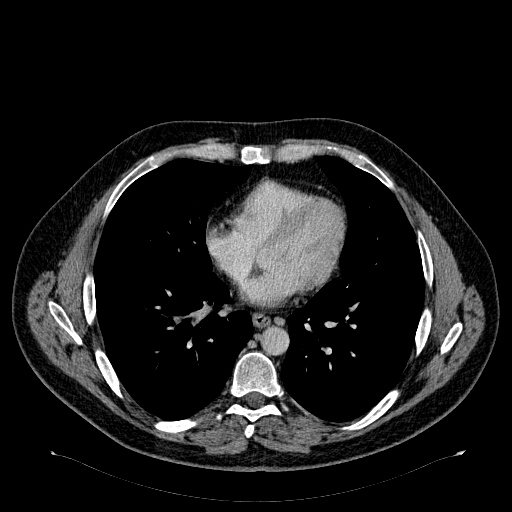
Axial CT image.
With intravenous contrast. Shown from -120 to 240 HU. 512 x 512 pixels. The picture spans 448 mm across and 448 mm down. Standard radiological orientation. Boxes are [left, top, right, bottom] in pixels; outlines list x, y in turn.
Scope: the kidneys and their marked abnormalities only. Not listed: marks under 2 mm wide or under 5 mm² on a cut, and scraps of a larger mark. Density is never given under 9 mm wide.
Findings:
No kidney is on this slice, which lies roughly 11 cm above the level of the kidneys.